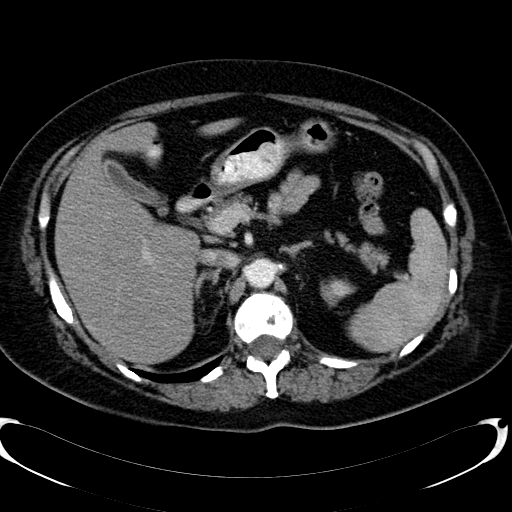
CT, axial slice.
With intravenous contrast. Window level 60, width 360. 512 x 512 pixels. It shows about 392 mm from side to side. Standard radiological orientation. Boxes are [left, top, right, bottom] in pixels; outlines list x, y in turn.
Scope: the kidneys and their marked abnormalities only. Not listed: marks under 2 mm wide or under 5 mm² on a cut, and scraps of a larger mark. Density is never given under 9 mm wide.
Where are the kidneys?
No right kidney on this image. Left kidney tissue: [321, 278, 357, 308], cut through its upper pole.
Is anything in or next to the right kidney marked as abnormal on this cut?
No.
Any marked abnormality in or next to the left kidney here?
No. The left kidney shows no marked focal abnormality here.